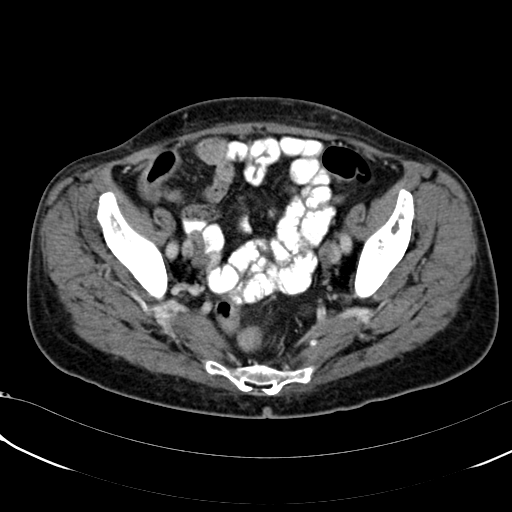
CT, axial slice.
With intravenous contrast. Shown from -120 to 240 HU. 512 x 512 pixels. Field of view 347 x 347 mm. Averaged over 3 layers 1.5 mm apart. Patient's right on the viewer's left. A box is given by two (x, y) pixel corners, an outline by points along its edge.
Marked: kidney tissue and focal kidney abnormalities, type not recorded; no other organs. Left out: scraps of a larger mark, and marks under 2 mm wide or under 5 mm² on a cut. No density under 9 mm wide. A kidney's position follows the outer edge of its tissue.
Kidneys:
No kidney is on this slice, which lies about 9 cm below the level of the kidneys.